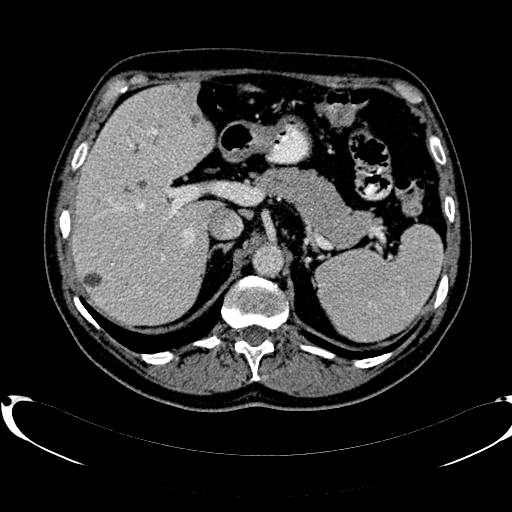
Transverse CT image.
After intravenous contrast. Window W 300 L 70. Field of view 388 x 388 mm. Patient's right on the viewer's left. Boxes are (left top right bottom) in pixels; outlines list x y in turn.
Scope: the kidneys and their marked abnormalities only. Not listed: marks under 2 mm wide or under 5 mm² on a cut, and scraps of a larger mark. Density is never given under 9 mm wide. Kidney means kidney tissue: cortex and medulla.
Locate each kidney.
No kidney is on this slice, which lies less than 3 cm above the level of the kidneys.
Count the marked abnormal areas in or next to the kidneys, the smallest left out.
None.